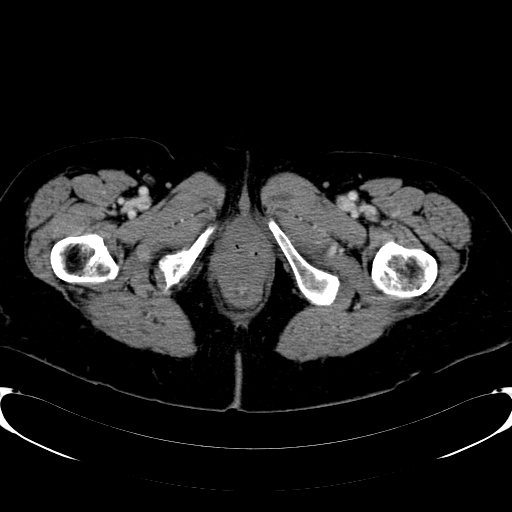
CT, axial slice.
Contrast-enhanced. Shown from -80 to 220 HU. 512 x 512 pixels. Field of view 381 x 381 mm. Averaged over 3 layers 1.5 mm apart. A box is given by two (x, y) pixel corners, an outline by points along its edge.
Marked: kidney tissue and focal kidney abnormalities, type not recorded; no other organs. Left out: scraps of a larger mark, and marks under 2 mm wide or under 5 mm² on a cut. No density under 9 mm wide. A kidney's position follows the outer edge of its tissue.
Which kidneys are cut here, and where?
No kidney is on this slice, which lies roughly 19 cm below the level of the kidneys.
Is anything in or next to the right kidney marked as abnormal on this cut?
No.
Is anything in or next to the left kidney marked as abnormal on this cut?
No.